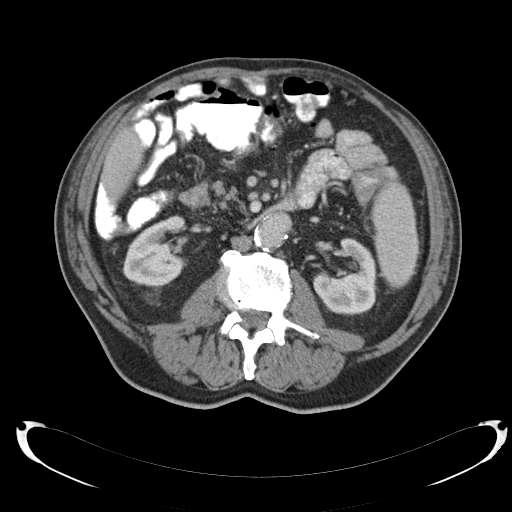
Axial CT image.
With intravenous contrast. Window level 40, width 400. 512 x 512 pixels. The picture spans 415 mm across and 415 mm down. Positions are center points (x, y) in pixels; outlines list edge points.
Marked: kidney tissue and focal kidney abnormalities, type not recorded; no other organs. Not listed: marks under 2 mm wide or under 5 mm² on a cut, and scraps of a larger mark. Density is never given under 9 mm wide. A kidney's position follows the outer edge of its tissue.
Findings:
Right kidney tissue: outline (171, 217) (178, 217) (184, 220) (182, 232) (178, 234) (165, 234) (161, 238) (160, 242) (172, 255) (181, 258) (184, 262) (180, 277) (169, 284) (161, 286) (139, 283) (129, 278) (123, 271) (123, 267) (126, 255) (134, 240) (144, 229), cut through its interpolar region. Left kidney tissue: outline (345, 238) (355, 239) (362, 246) (368, 249) (375, 263) (374, 305) (370, 310) (363, 313) (355, 313) (354, 315) (343, 315) (342, 313) (336, 313) (328, 310) (321, 300) (321, 298) (317, 295) (315, 287) (313, 286) (313, 279) (315, 278) (315, 276) (320, 274) (327, 275) (329, 278) (339, 280) (343, 279) (345, 276) (350, 274) (356, 274) (358, 272) (360, 268) (358, 264) (355, 263) (352, 258) (343, 257) (342, 254) (343, 252) (341, 241), at the level of its interpolar region.
No focal lesion is recorded in the right kidney on this cut.